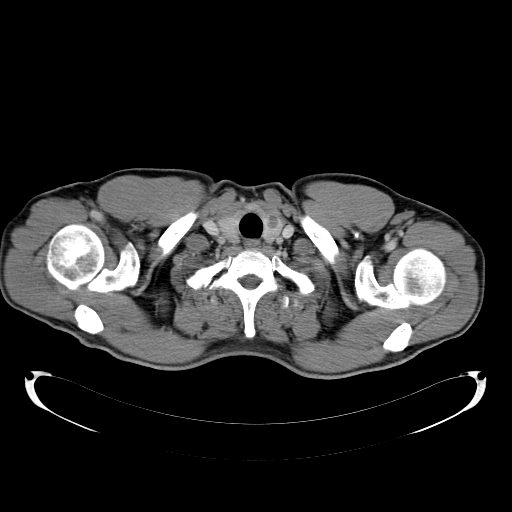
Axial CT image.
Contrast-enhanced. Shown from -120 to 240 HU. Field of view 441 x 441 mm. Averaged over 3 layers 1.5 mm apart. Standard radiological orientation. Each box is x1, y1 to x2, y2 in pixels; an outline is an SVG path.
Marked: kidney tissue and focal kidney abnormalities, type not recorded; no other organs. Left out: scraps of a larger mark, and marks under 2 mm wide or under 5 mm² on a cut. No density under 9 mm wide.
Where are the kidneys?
The slice lies above the level of the kidneys, by about 30 cm; no kidney tissue is cut.
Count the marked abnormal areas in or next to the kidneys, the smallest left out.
None.